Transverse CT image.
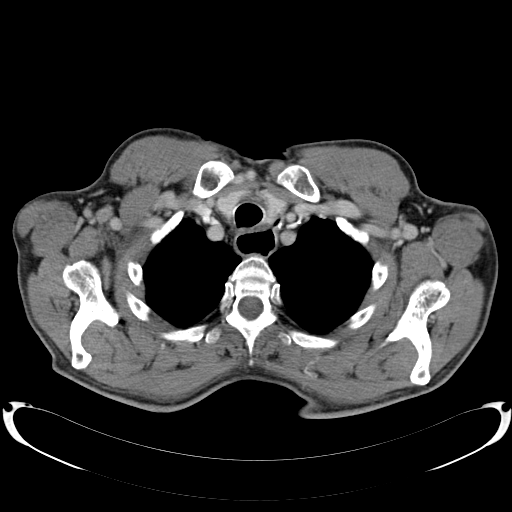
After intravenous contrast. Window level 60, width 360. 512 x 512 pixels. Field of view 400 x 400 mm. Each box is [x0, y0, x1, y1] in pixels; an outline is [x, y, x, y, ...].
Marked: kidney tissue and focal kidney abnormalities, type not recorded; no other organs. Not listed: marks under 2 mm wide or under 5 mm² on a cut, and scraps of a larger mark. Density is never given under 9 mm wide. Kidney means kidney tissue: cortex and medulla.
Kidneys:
No kidney is on this slice, which lies about 19 cm above the level of the kidneys.